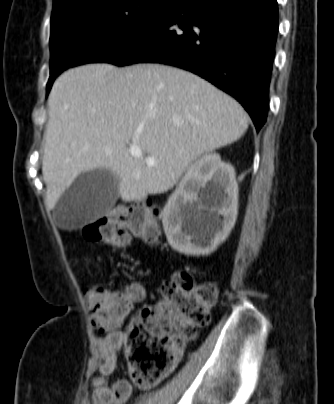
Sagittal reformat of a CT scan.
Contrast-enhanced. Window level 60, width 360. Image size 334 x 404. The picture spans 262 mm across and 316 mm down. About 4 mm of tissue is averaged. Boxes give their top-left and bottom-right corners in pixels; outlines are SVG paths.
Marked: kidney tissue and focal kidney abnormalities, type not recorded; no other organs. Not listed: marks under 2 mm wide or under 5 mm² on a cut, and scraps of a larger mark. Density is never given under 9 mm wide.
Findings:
Right kidney tissue: x1=160 y1=151 x2=241 y2=257.
The right kidney shows no marked lesion here.